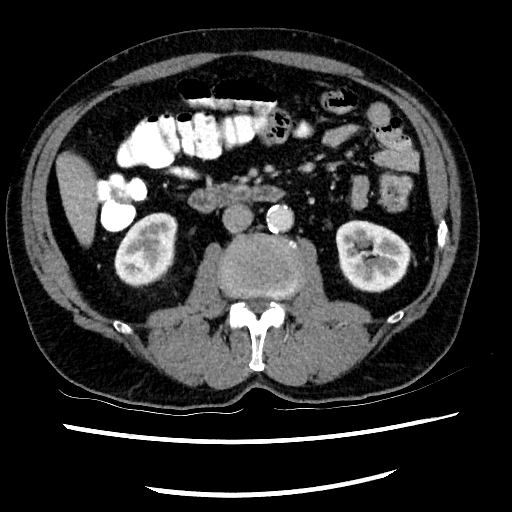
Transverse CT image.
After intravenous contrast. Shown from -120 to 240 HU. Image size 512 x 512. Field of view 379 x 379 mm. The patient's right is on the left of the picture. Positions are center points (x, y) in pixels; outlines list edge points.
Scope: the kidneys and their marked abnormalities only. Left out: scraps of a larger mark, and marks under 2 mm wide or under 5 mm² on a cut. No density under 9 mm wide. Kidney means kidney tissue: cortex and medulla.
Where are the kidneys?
Right kidney tissue: outline (153, 213) (166, 213) (167, 215) (170, 215) (176, 219) (177, 234) (176, 240) (174, 241) (174, 257) (172, 265) (168, 268) (166, 273) (161, 278) (153, 282) (150, 282) (149, 284) (128, 284) (119, 276) (118, 271) (116, 270) (116, 254) (118, 253) (120, 243) (122, 242) (124, 236) (128, 233) (128, 231) (143, 217) (151, 215). Left kidney tissue: outline (353, 220) (361, 220) (364, 222) (369, 222) (384, 227) (387, 230) (392, 231) (398, 236) (400, 236) (407, 243) (409, 252) (411, 253) (407, 270) (405, 271) (404, 276) (400, 279) (400, 281) (398, 281) (390, 288) (382, 290) (381, 292) (372, 292) (371, 290) (359, 289) (347, 280) (342, 270) (340, 269) (338, 246) (336, 245) (336, 232) (338, 231) (340, 226) (352, 222).
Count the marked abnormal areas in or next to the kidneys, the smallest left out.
None.
No focal lesion is recorded in either kidney on this cut.